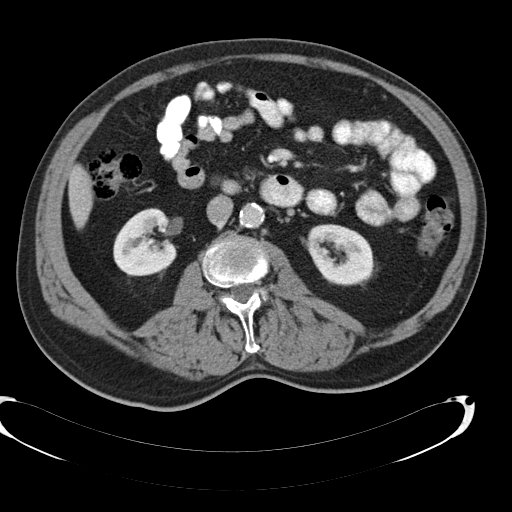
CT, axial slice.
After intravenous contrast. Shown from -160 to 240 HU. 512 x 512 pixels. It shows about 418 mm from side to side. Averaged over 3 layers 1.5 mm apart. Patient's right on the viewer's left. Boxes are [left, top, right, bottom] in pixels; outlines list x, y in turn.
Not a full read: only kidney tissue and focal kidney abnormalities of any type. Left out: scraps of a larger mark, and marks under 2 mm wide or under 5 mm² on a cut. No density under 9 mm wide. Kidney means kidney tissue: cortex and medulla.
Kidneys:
Right kidney tissue: outline [151, 208, 157, 208, 164, 213, 165, 217, 167, 218, 167, 225, 165, 226, 165, 230, 160, 229, 159, 227, 155, 227, 152, 230, 152, 232, 144, 235, 143, 237, 138, 237, 132, 243, 132, 246, 138, 247, 143, 239, 147, 243, 149, 240, 153, 240, 152, 244, 156, 245, 159, 250, 161, 250, 164, 248, 165, 241, 168, 240, 171, 244, 173, 244, 175, 248, 175, 257, 170, 265, 163, 271, 154, 273, 151, 276, 129, 276, 124, 271, 122, 271, 114, 259, 113, 249, 115, 241, 121, 229, 131, 218, 133, 218, 136, 214], cut through its middle third. Left kidney [305, 222, 376, 286].
- The right kidney has a focal abnormality of 11 mm, at [131, 236, 144, 248].
No focal abnormality is marked in the left kidney on this image.